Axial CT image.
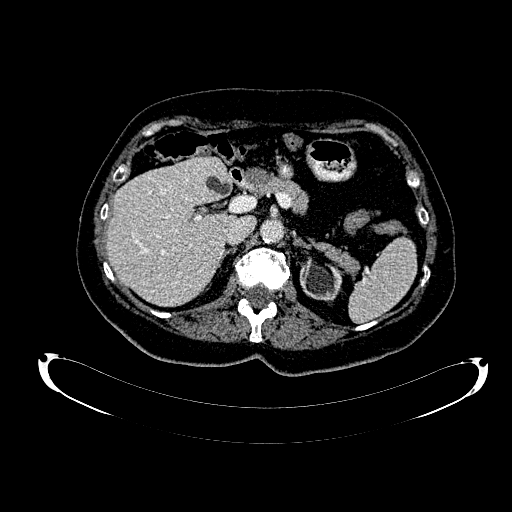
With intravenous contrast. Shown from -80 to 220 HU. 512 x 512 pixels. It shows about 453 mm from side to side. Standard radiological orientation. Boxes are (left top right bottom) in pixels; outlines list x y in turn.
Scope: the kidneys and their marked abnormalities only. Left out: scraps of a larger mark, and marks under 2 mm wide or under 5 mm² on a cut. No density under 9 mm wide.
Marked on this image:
The right kidney is not seen on this cut. Left kidney tissue: outline (330 265 338 270 342 277 342 284 339 293 332 300 317 300 307 295 303 291 300 282 300 271 301 269 305 268 305 283 307 287 312 292 323 293 327 292 332 285 332 274 330 270).
No focal abnormality is marked in the left kidney on this image.